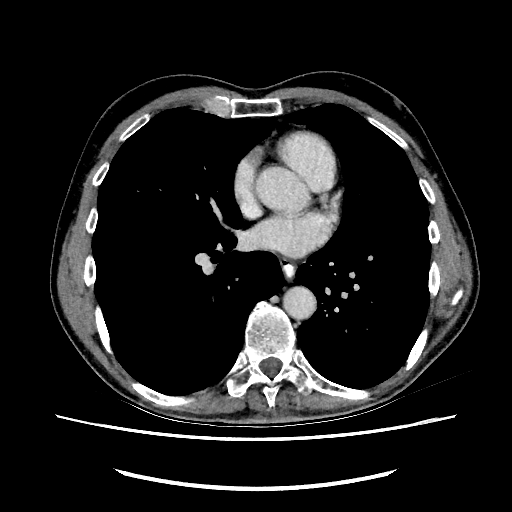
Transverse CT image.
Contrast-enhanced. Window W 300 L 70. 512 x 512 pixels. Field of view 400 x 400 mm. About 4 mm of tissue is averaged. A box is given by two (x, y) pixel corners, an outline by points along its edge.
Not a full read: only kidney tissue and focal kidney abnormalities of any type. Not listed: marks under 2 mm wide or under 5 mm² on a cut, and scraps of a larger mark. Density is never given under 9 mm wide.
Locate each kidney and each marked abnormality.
This slice is roughly 10 cm above the level of the kidneys and shows no kidney.